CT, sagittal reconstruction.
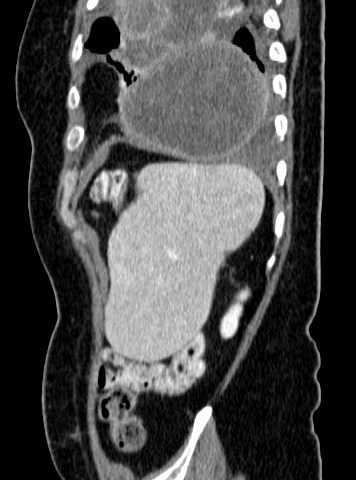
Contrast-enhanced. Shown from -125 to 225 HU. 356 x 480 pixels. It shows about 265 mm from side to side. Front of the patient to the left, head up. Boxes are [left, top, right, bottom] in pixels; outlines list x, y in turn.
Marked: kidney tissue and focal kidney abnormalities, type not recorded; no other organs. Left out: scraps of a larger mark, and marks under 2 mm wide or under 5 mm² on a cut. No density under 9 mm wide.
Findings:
Left kidney tissue: [219, 290, 251, 339].
No focal abnormality is marked in the left kidney on this image.